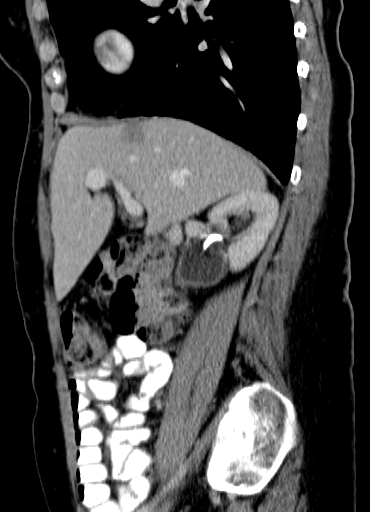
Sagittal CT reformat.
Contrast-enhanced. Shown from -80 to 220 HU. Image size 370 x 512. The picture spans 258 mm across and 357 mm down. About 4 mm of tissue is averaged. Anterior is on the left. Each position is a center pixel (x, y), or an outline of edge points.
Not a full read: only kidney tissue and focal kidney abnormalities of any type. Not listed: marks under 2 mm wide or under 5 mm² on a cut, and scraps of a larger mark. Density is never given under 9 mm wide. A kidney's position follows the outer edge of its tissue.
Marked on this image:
Right kidney tissue: outline (243, 191) (262, 191) (267, 194) (275, 196) (278, 199) (278, 214) (276, 221) (273, 225) (272, 231) (262, 250) (255, 258) (245, 266) (239, 270) (234, 270) (230, 267) (229, 258) (226, 256) (228, 244) (233, 238) (238, 236) (247, 229) (252, 222) (254, 217) (250, 212) (246, 215) (229, 215) (227, 217) (228, 219) (226, 222) (226, 227) (222, 229) (218, 224) (211, 224) (209, 222) (208, 215) (211, 209) (217, 203) (232, 194).
The right kidney shows no marked lesion here.